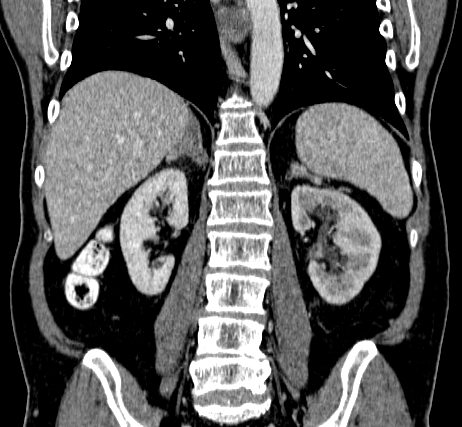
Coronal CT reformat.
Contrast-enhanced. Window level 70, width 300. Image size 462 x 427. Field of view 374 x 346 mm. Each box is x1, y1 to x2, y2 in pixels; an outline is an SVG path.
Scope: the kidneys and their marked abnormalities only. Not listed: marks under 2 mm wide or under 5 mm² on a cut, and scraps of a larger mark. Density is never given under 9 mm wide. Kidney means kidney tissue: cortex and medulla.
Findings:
Right kidney tissue: x1=118 y1=165 x2=191 y2=298. The left renal parenchyma is at x1=289 y1=183 x2=384 y2=307.
[{"finding": "lesion in the left renal pelvis", "notes": "only its edge is cut here", "location": "x1=309 y1=245 x2=323 y2=255"}]
The right kidney shows no marked focal lesion here.